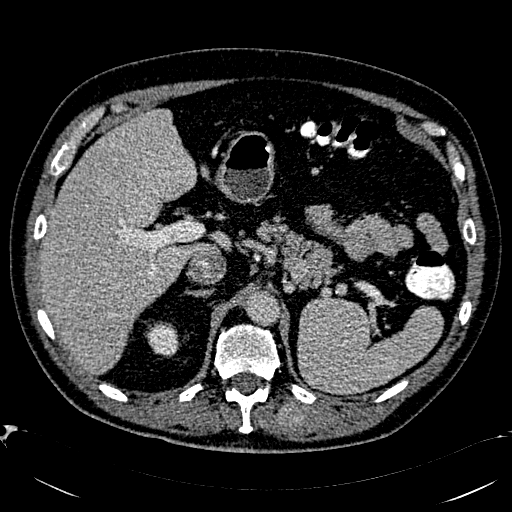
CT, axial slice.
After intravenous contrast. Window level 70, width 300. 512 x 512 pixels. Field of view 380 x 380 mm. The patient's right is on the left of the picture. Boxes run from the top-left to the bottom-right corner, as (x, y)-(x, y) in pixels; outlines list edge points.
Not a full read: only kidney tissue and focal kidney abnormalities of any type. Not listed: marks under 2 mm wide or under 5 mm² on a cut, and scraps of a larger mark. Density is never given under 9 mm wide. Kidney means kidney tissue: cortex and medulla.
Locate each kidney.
Right kidney (144, 324)-(180, 356); the slice crosses its upper third. No left kidney on this image.
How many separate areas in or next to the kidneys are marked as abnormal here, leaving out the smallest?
None.
The right kidney shows no marked focal abnormality here.